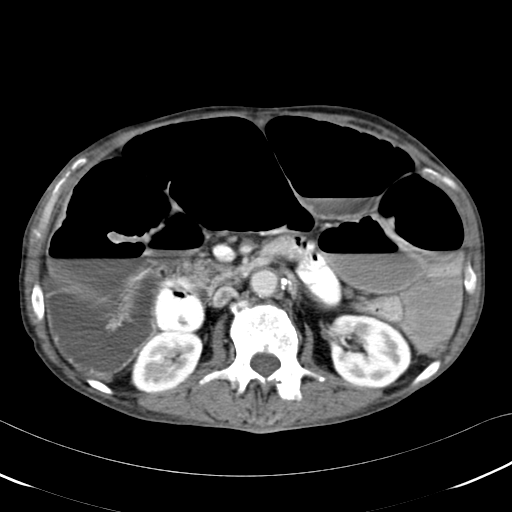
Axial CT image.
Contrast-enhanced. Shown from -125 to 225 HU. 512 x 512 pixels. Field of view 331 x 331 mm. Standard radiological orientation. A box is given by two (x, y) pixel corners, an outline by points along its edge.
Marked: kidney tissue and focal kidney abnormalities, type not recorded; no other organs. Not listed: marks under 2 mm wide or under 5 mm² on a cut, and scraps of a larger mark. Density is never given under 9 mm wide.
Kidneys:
Right kidney tissue: (132, 331)-(204, 393), at the level of its lower pole. Left kidney (329, 314)-(412, 389).
No focal abnormality is marked in either kidney on this image.